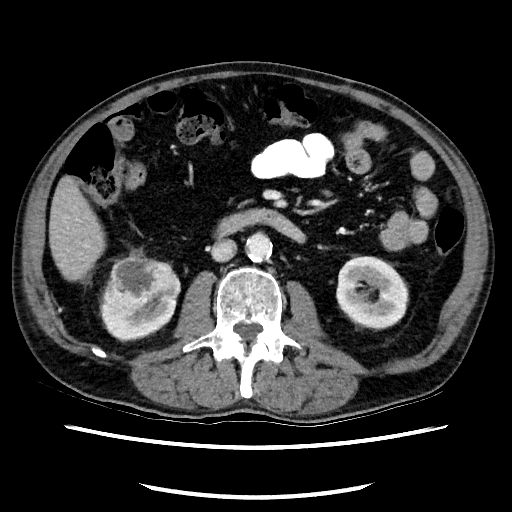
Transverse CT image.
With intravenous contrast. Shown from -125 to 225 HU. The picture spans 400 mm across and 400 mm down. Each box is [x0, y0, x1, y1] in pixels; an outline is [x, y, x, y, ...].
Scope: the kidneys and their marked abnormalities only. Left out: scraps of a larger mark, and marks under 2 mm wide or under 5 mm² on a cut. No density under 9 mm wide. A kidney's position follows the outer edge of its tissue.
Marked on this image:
Right kidney tissue: outline [129, 257, 149, 259, 166, 264, 173, 270, 177, 276, 178, 281, 180, 283, 180, 292, 171, 317, 160, 328, 142, 338, 119, 339, 110, 333, 103, 318, 103, 305, 106, 297, 107, 287, 111, 279, 112, 267, 114, 269, 117, 262, 125, 260, 124, 263, 119, 265, 116, 270, 118, 290, 121, 292, 127, 290, 137, 297, 139, 296, 144, 290, 149, 290, 153, 281, 153, 276, 145, 270, 144, 264, 139, 261, 127, 261, 127, 258], at the level of its lower pole. Left kidney tissue: outline [358, 256, 375, 257, 376, 259, 387, 262, 397, 271, 403, 279, 404, 283, 406, 284, 408, 289, 407, 307, 402, 319, 398, 323, 383, 329, 367, 328, 366, 326, 357, 324, 349, 319, 346, 313, 339, 306, 337, 300, 339, 271, 347, 261, 354, 259].
- Focal lesion of the right kidney, anterior part, 31 mm, at [115, 260, 154, 298]; attenuation near 25 HU, darker than the nearby kidney tissue (about 125 HU).
No focal lesion is recorded in the left kidney on this cut.